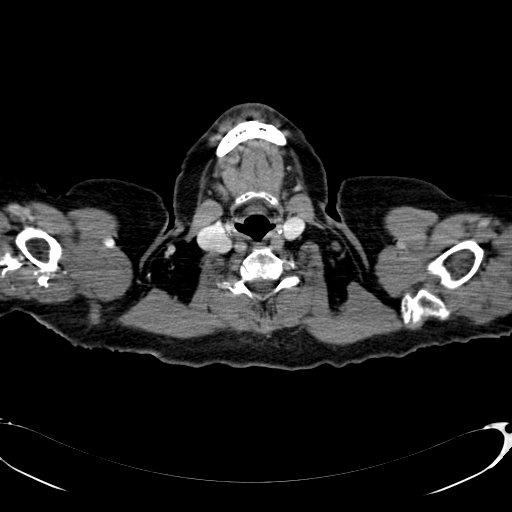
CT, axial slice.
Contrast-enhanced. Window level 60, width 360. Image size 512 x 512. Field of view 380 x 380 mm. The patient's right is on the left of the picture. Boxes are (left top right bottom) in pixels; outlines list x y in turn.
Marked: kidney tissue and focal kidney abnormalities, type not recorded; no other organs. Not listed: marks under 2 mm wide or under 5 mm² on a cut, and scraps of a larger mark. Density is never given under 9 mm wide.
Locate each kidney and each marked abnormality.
This slice is roughly 29 cm above the level of the kidneys and shows no kidney.